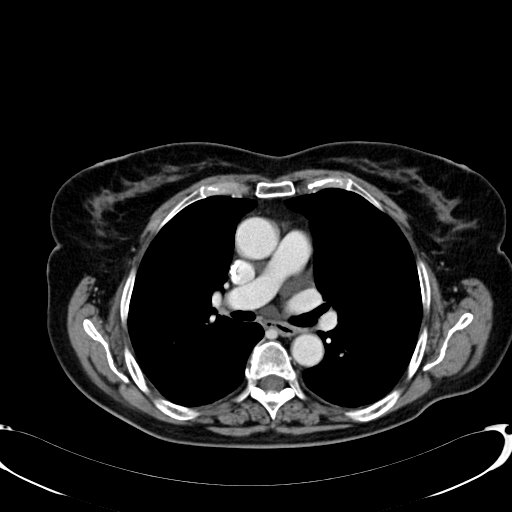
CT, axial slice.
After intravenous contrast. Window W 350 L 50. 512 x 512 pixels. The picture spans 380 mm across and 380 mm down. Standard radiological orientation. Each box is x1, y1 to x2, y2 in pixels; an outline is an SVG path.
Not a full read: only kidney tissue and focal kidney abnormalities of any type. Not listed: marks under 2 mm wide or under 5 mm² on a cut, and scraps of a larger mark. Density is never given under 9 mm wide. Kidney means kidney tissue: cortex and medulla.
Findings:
The slice lies above the level of the kidneys, by roughly 15 cm; no kidney tissue is cut.